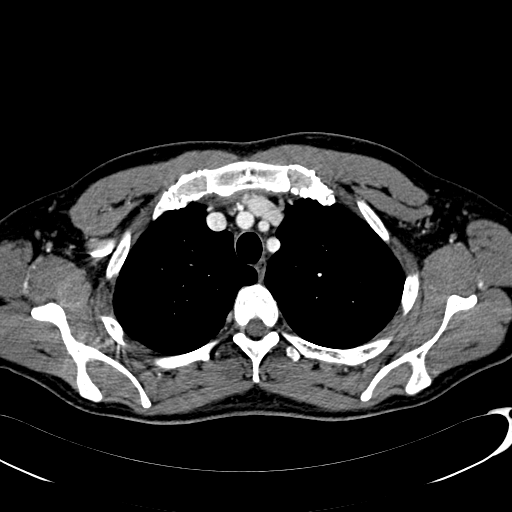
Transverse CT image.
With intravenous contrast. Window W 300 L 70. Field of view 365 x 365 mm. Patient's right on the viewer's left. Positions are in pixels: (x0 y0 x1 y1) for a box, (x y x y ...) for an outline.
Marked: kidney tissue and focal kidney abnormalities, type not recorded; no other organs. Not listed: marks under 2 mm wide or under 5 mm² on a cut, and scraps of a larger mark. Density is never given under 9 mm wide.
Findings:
No kidney is on this slice, which lies about 24 cm above the level of the kidneys.